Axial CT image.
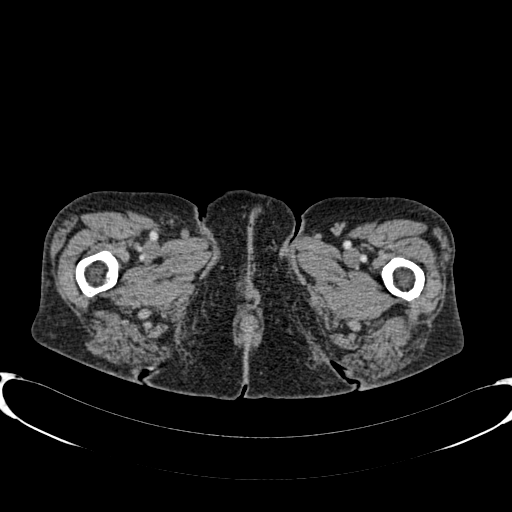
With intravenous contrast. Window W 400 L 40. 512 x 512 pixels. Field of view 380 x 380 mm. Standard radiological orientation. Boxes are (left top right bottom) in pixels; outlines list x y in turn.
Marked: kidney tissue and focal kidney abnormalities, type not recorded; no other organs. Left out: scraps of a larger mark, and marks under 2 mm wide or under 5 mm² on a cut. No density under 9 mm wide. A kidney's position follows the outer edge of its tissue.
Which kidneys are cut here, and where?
This slice is roughly 21 cm below the level of the kidney and shows no kidney.
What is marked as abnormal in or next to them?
None.